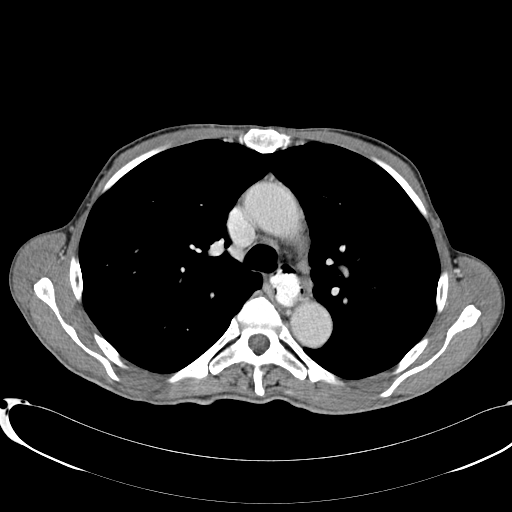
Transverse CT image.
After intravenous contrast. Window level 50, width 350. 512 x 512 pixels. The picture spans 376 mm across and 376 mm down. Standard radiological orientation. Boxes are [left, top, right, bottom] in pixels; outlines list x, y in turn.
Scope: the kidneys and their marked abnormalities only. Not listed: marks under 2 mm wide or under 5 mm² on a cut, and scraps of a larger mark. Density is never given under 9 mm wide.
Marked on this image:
No kidney is on this slice, which lies about 16 cm above the level of the kidneys.